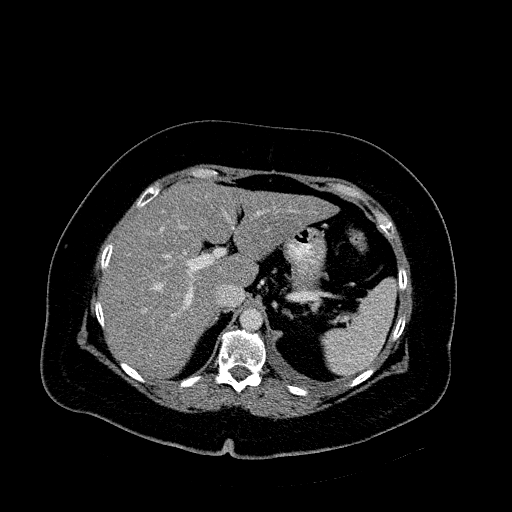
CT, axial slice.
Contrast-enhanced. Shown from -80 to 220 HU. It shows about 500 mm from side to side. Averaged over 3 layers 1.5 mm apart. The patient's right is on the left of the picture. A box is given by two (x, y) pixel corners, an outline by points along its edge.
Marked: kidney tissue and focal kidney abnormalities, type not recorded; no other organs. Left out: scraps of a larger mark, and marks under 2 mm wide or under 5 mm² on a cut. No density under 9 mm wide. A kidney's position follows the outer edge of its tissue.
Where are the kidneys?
This slice is less than 3 cm above the level of the kidneys and shows no kidney.
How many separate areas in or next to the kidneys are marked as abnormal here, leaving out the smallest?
None.